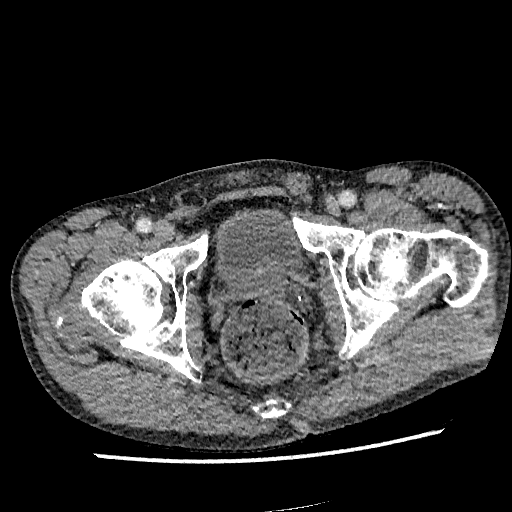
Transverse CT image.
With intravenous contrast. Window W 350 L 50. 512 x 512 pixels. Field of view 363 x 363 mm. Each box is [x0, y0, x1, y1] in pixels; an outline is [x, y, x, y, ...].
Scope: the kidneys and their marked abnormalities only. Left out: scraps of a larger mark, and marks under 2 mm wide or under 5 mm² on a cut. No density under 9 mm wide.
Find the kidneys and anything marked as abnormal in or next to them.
The slice lies below the level of the kidneys, by about 15 cm; no kidney tissue is cut.